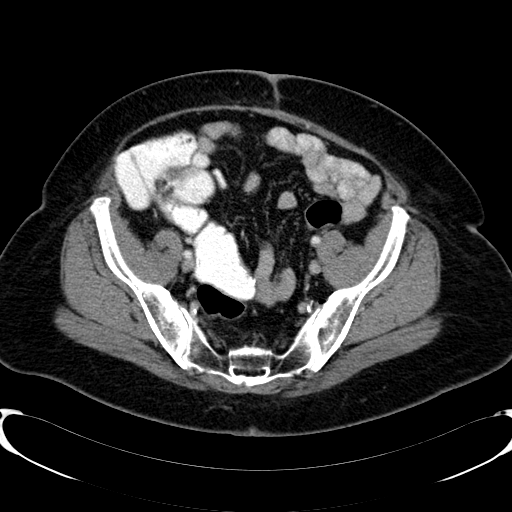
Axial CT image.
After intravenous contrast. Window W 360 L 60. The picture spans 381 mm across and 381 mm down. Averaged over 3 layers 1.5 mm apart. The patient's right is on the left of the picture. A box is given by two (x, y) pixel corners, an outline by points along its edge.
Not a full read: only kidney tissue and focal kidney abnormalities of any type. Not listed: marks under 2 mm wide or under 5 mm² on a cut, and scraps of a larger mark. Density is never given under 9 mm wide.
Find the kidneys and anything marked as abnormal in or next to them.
No kidney is on this slice, which lies about 9 cm below the level of the kidneys.